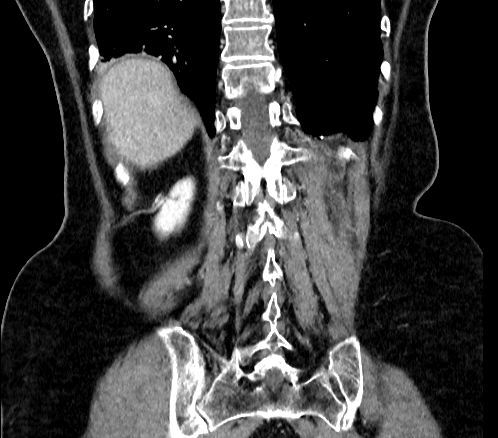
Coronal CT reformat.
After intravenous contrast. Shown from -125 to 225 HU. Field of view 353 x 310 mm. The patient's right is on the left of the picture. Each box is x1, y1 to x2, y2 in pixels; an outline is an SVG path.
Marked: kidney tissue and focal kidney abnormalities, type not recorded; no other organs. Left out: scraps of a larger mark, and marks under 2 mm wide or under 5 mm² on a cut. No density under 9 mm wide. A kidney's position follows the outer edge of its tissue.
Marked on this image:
Right kidney x1=152 y1=178 x2=197 y2=235. No left kidney on this image.
The right kidney shows no marked focal abnormality here.